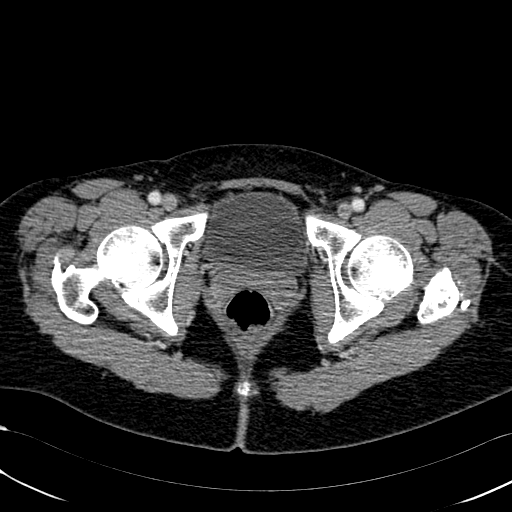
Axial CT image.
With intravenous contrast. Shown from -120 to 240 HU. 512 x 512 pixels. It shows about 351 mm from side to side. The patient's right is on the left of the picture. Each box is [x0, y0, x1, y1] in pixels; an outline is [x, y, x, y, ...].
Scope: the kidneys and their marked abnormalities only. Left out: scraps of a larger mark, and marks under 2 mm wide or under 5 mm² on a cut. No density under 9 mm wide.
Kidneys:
This slice is about 18 cm below the level of the kidneys and shows no kidney.